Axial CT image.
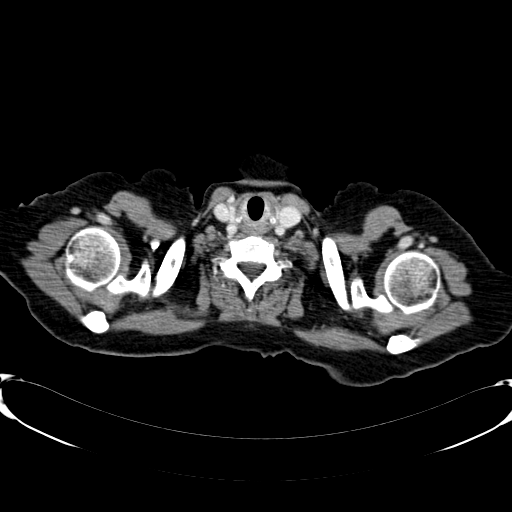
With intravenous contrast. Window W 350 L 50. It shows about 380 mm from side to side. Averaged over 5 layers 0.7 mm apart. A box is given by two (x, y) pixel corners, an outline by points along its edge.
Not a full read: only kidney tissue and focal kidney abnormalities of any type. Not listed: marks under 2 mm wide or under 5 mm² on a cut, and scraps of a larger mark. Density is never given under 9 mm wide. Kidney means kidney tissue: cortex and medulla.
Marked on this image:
No kidney is on this slice, which lies about 31 cm above the level of the kidney.